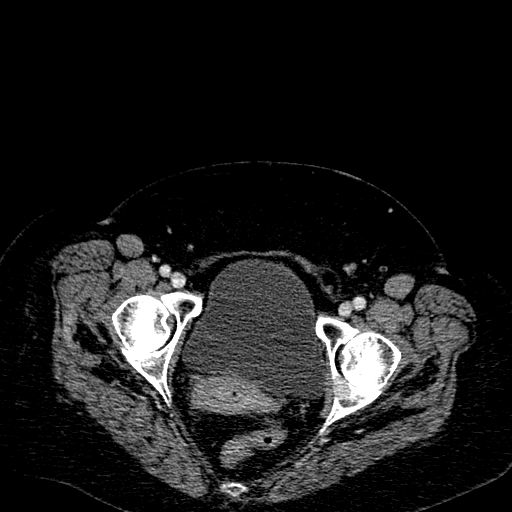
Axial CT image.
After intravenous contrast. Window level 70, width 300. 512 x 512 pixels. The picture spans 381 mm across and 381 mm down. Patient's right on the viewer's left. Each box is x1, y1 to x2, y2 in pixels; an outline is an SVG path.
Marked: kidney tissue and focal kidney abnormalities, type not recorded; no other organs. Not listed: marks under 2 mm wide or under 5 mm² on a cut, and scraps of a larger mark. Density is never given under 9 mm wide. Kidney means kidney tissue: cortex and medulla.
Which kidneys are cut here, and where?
No kidney is on this slice, which lies roughly 15 cm below the level of the kidneys.
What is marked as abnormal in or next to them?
None.